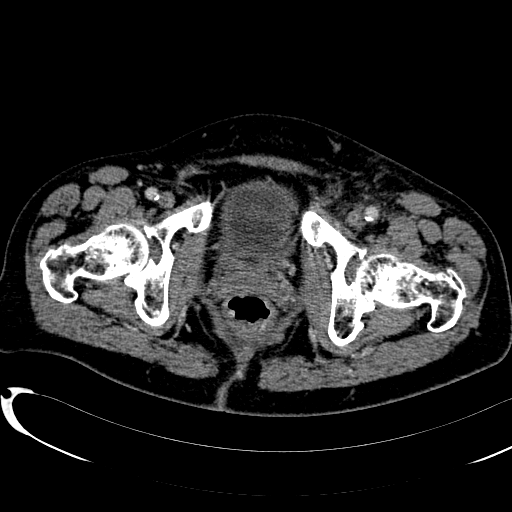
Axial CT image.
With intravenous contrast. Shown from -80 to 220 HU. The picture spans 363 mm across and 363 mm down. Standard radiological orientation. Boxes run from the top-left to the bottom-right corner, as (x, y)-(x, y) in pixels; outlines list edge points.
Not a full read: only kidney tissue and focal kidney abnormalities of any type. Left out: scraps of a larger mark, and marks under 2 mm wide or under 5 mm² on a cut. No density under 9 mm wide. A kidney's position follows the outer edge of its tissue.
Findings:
No kidney is on this slice, which lies roughly 14 cm below the level of the kidneys.